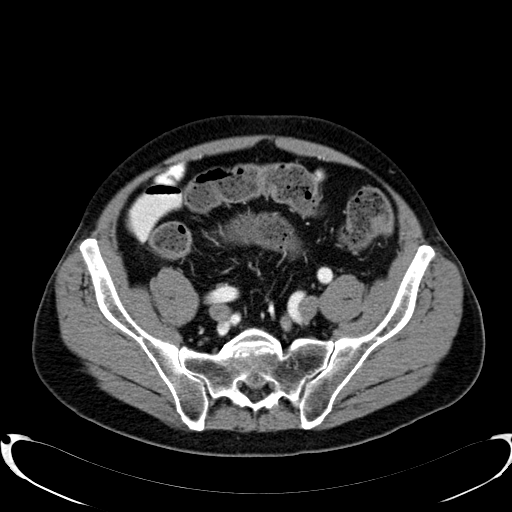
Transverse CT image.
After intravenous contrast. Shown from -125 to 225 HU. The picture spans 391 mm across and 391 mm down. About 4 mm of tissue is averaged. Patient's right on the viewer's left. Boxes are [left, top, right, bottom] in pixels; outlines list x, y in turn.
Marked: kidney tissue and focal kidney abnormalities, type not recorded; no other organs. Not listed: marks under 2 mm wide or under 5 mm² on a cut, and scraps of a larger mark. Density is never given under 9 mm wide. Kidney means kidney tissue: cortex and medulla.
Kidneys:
The slice lies below the level of the kidney, by roughly 8 cm; no kidney tissue is cut.